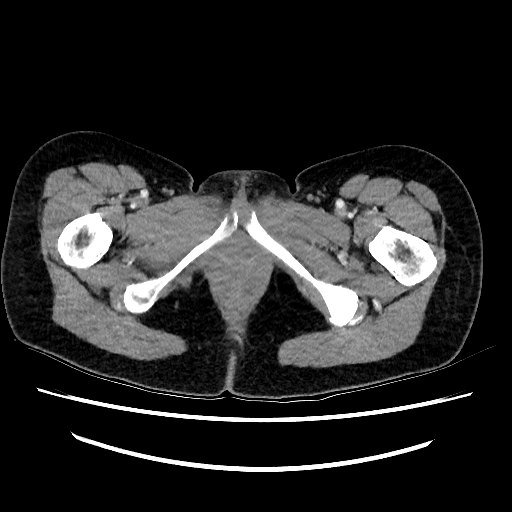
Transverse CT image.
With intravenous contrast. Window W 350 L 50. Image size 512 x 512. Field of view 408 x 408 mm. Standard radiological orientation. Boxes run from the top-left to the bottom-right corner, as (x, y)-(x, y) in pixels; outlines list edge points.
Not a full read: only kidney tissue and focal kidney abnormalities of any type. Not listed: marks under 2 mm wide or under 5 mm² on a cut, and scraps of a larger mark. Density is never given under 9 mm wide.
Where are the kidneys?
No kidney is on this slice, which lies about 24 cm below the level of the kidneys.
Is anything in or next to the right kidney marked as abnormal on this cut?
No.
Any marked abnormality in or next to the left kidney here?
No.